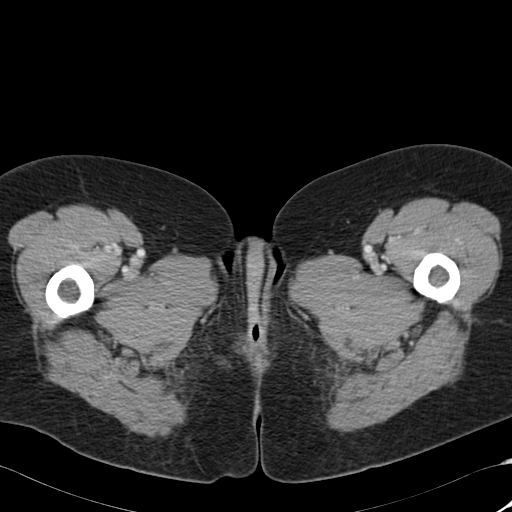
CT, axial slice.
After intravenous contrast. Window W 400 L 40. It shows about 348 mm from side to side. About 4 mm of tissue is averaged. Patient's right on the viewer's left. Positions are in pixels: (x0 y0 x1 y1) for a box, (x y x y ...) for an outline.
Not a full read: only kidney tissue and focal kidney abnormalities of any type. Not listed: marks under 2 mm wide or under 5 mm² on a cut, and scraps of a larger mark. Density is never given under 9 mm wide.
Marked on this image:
No kidney is on this slice, which lies roughly 21 cm below the level of the kidneys.